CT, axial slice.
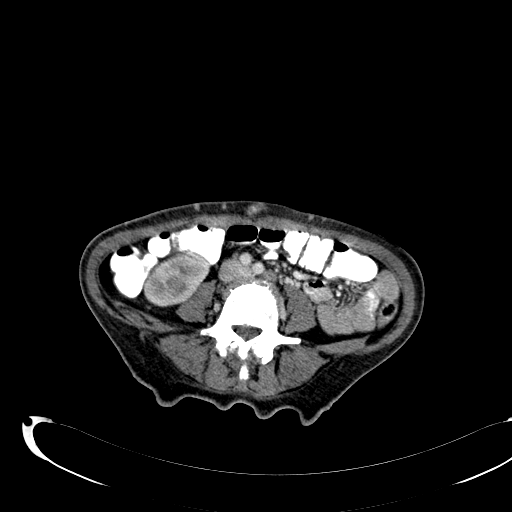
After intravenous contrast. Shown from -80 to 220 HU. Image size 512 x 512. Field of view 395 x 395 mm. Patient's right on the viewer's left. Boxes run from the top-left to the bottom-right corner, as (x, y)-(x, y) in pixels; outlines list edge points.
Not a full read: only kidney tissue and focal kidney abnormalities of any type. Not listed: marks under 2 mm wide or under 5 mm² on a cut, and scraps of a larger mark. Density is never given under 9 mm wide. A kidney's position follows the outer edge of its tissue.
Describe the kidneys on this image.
Right kidney tissue: outline (183, 256) (200, 256) (203, 257) (207, 263) (207, 274) (198, 285) (194, 293) (185, 300) (168, 306) (157, 305) (150, 301) (146, 296) (146, 284) (151, 275) (163, 264) (172, 259); the slice crosses its lower pole. No left kidney on this image.